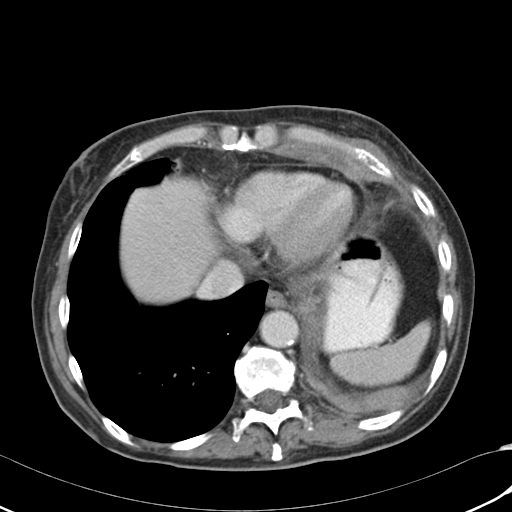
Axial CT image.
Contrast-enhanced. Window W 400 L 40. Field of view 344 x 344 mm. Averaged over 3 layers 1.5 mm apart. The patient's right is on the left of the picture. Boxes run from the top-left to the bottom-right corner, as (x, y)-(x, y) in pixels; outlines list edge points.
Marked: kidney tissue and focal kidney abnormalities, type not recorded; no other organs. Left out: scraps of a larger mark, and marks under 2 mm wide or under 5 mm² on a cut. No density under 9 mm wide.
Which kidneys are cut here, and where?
No kidney is on this slice, which lies roughly 5 cm above the level of the kidneys.
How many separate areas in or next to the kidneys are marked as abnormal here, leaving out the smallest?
None.